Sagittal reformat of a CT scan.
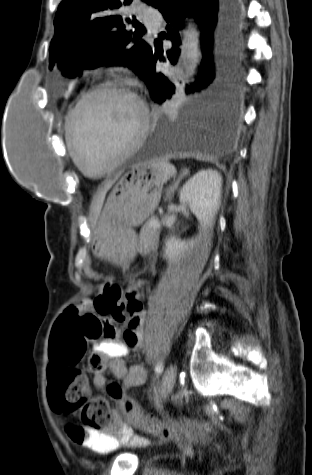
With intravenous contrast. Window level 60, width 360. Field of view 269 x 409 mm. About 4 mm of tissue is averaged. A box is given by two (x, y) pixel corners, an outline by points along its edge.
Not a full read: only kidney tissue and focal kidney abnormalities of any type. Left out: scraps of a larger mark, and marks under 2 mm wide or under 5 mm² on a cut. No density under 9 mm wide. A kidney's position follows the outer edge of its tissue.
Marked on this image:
Left kidney tissue: in two parts, outline (171, 236) (178, 237) (182, 240) (192, 240) (195, 244) (192, 246) (189, 246) (188, 250) (184, 254) (181, 254) (177, 258) (174, 258) (172, 261) (168, 261) (164, 256) (163, 251) (164, 250) (164, 243) and outline (207, 169) (216, 169) (221, 174) (222, 187) (214, 219) (208, 226) (208, 228) (203, 232) (198, 229) (198, 221) (190, 208) (180, 201) (180, 191) (190, 177) (199, 171).